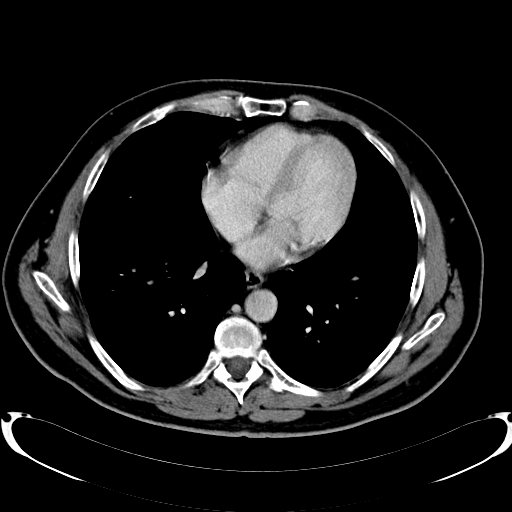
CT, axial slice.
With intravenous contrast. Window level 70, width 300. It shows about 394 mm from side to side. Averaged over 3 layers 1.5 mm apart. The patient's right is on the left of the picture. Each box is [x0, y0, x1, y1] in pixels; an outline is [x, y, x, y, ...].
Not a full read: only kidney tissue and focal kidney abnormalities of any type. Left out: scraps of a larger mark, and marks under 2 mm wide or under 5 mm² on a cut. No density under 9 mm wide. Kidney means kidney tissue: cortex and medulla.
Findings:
No kidney is on this slice, which lies roughly 9 cm above the level of the kidneys.